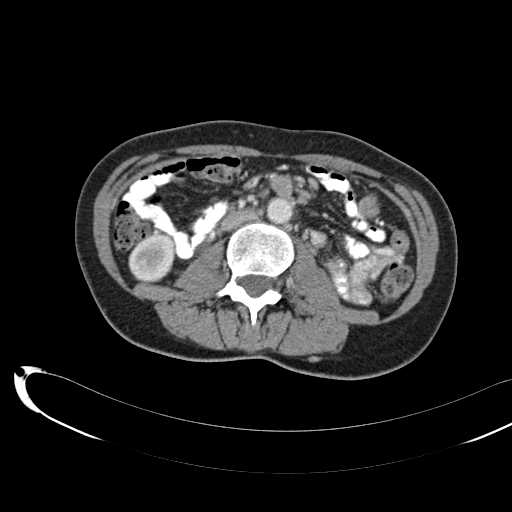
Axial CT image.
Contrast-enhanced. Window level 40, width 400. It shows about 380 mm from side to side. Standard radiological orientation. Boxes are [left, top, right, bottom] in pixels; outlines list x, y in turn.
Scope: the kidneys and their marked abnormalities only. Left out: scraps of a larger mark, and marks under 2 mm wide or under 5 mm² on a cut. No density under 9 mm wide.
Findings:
Right kidney tissue: [127, 232, 176, 284], at the level of its lower pole. The left kidney is not seen on this cut.
The right kidney shows no marked focal abnormality here.